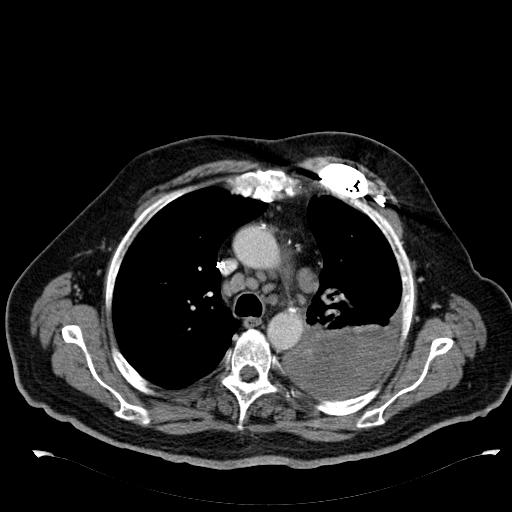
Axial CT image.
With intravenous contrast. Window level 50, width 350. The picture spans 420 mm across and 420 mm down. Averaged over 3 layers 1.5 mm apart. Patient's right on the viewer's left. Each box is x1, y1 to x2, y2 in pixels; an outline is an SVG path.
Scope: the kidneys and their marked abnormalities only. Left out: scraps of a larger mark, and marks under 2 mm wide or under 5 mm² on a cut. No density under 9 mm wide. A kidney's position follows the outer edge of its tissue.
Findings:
This slice is about 19 cm above the level of the kidneys and shows no kidney.